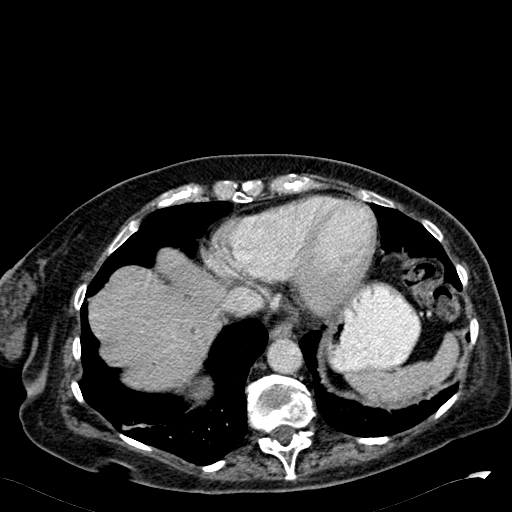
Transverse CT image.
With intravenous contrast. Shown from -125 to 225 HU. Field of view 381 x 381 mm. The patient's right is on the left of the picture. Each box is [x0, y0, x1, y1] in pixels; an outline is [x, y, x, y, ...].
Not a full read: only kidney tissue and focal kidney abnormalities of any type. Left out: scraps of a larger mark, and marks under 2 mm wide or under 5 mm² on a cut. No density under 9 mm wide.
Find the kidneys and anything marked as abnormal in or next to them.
The slice lies above the level of the kidneys, by about 3 cm; no kidney tissue is cut.